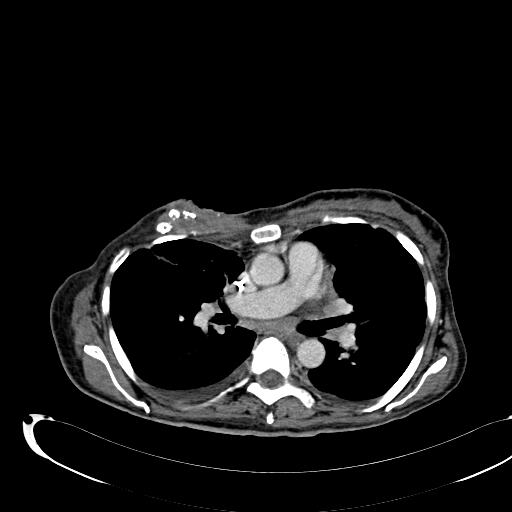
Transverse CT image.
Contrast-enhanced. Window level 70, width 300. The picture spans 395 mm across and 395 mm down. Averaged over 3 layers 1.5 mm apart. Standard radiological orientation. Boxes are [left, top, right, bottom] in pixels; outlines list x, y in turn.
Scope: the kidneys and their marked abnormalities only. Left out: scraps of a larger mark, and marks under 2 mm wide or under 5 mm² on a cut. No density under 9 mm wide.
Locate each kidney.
The slice lies above the level of the kidneys, by about 12 cm; no kidney tissue is cut.
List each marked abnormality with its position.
None.